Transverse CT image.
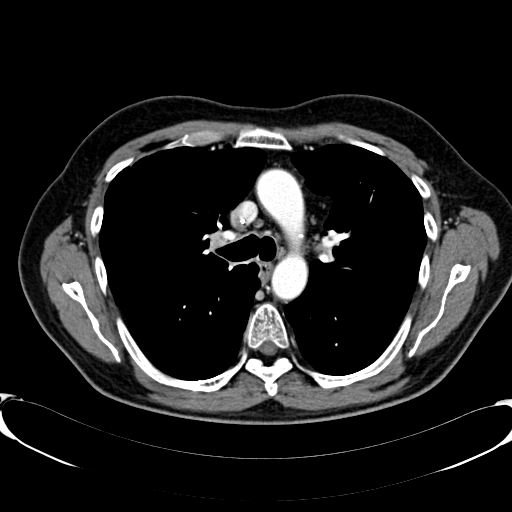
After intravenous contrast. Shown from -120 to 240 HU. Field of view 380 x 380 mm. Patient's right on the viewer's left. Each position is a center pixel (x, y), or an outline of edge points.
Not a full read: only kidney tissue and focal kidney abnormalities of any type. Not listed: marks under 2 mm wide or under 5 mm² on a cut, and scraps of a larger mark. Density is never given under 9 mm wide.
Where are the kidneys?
No kidney is on this slice, which lies roughly 21 cm above the level of the kidneys.
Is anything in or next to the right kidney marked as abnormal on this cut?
No.
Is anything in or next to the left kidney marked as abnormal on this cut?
No.